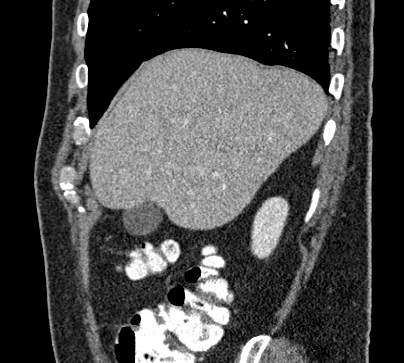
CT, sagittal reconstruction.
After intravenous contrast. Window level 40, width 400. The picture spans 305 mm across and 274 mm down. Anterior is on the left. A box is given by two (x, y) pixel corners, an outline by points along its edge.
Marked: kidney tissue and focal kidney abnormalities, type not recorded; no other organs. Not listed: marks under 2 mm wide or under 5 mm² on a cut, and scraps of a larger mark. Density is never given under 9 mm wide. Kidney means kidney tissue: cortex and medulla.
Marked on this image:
The right renal parenchyma is at (249, 194)-(291, 260).
No abnormality is recorded in the right kidney on this cut.